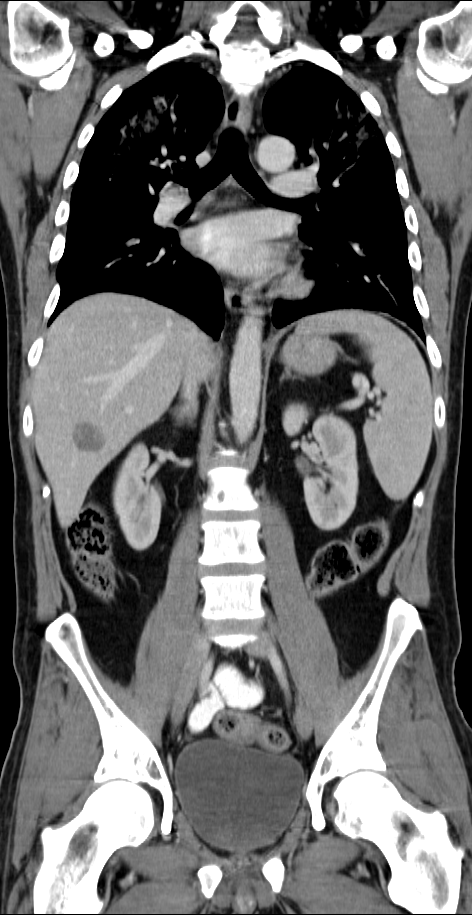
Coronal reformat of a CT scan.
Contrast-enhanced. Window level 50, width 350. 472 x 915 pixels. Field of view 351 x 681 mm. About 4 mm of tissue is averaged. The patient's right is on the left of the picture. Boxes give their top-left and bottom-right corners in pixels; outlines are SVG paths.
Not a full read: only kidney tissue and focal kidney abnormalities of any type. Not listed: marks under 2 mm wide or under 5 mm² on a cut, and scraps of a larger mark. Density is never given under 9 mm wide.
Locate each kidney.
Right kidney tissue: x1=111 y1=442 x2=163 y2=552. Left kidney tissue: in two parts, outline M292 404H298L305 406L309 412V416L307 422L302 427L301 431L295 436L290 437L285 432L283 426V415L286 408L289 405Z and outline M323 414H333L347 422L351 426L356 438V453L358 459L359 479L356 505L350 518L338 530H320L316 526L308 511L304 496V479L306 476H310L311 479L318 481L327 493L331 488V484L327 476L328 471L326 468V463L324 461L322 451L313 437L312 433L314 422Z.
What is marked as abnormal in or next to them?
No lesion is recorded in either kidney on this cut.